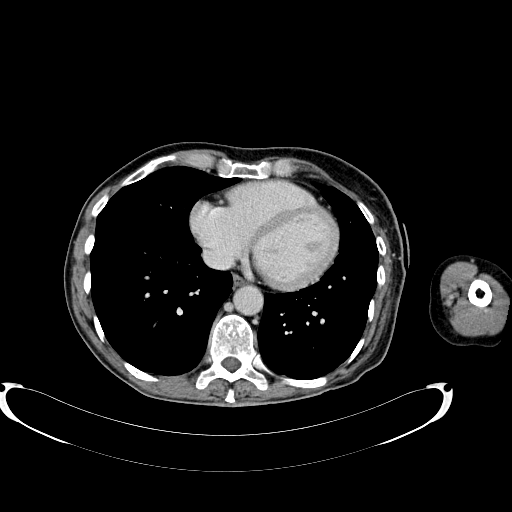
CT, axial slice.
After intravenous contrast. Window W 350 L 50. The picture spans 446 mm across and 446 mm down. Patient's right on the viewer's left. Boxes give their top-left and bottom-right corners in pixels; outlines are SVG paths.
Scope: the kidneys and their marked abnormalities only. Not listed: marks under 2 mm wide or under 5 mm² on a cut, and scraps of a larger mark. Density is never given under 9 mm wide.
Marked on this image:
This slice is roughly 9 cm above the level of the kidneys and shows no kidney.